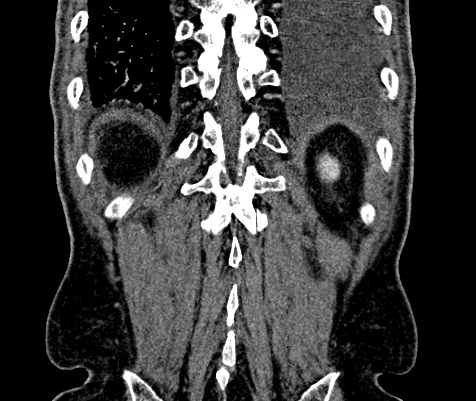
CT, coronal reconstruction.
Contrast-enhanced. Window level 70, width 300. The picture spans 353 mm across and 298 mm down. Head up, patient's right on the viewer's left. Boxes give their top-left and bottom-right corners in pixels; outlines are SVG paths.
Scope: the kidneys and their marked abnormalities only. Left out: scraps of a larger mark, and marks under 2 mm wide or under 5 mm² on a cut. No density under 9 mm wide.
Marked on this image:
No right kidney on this image. Left kidney tissue: outline M320 155H331L338 159L337 172L335 178L333 180H325L321 176L315 160Z.